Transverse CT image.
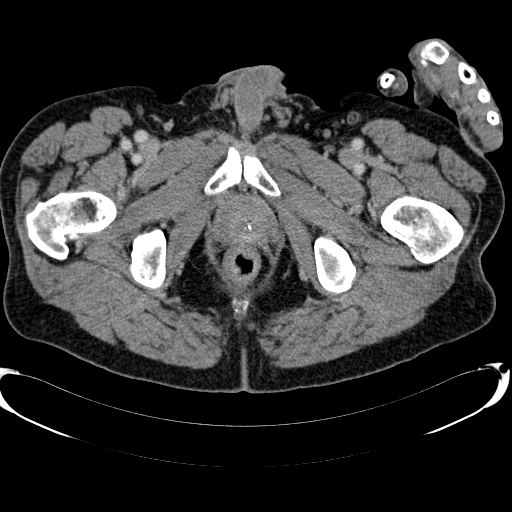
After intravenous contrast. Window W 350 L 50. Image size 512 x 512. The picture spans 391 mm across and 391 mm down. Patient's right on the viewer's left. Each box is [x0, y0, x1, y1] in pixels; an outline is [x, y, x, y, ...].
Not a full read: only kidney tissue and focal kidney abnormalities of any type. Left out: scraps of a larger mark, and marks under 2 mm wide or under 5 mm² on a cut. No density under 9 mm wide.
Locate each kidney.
The slice lies below the level of the kidneys, by roughly 20 cm; no kidney tissue is cut.
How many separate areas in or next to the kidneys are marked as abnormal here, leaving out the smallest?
None.